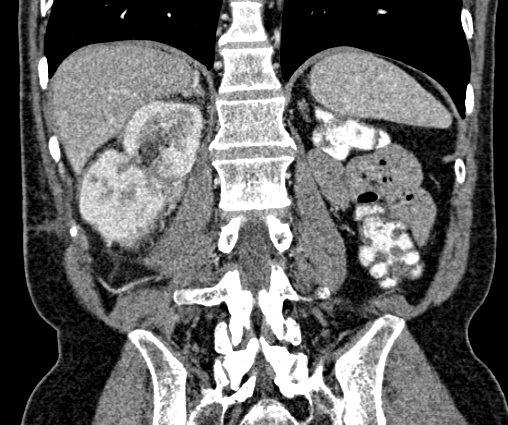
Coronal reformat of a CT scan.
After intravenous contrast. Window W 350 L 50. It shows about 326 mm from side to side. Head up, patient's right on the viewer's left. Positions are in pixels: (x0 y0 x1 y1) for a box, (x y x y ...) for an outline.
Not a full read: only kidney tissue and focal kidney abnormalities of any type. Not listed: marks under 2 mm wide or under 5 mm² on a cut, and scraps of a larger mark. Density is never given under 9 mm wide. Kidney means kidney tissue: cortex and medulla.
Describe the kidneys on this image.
Right kidney tissue: outline (154 101 173 101 197 107 204 119 204 127 201 131 199 148 196 154 195 161 191 165 191 168 187 171 185 180 166 180 164 183 159 183 155 187 155 188 161 191 168 199 174 199 175 202 170 206 160 209 149 222 148 226 145 227 140 233 135 235 125 245 120 245 112 236 108 235 102 227 90 224 82 217 80 213 79 203 81 186 85 177 88 174 88 170 98 158 107 152 115 152 120 154 124 152 124 136 126 134 128 122 131 119 131 117 141 107). There is no left kidney.
Right renal lesion, at (89 174 97 184); seen only at its margin on this cut.
2.0 x 1.4 cm lesion of the right kidney, medial mid portion, at (153 177 186 201); average density 90 HU, lower than the kidney tissue beside it (about 120 HU).